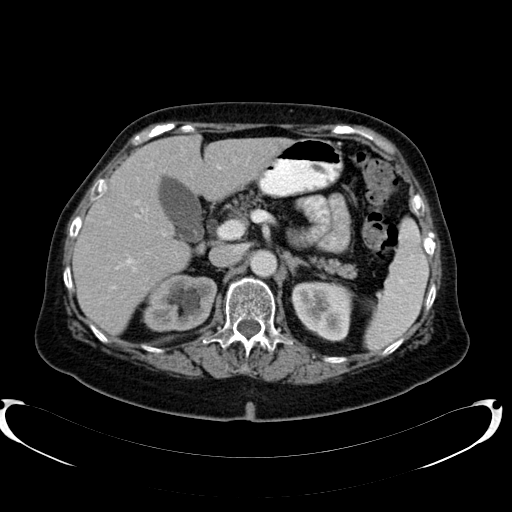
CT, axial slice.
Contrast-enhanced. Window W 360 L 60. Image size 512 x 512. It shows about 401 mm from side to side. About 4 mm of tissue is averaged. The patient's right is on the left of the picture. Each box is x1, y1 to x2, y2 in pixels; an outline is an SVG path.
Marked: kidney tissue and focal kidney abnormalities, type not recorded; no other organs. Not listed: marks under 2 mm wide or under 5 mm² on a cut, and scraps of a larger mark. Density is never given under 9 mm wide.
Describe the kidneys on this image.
The right renal parenchyma is at x1=143 y1=273 x2=219 y2=333. The left renal parenchyma is at x1=290 y1=280 x2=353 y2=343; the slice crosses its upper pole.
No focal abnormality is marked in either kidney on this image.